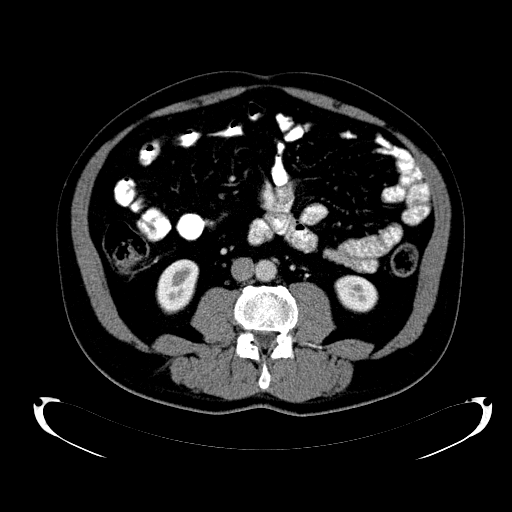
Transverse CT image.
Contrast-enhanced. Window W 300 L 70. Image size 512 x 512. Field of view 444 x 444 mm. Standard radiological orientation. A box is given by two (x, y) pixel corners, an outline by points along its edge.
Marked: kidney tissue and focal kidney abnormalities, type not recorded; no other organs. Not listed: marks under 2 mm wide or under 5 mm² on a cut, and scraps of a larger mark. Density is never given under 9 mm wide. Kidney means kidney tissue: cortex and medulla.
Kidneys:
Right kidney (155, 258)-(201, 315), at the level of its lower pole. Left kidney (333, 273)-(379, 315), cut through its lower pole.
No focal abnormality is marked in either kidney on this image.